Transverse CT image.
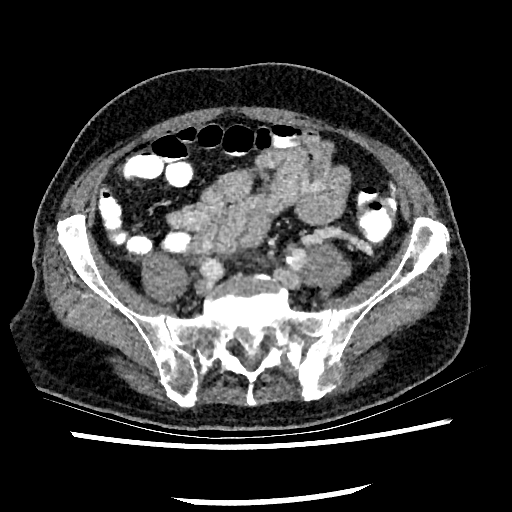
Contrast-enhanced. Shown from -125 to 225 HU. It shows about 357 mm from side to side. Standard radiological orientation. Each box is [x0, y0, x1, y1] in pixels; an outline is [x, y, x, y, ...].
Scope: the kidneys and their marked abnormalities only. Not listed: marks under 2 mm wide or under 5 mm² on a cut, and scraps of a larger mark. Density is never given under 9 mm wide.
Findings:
This slice is less than 3 cm below the level of the kidneys and shows no kidney.